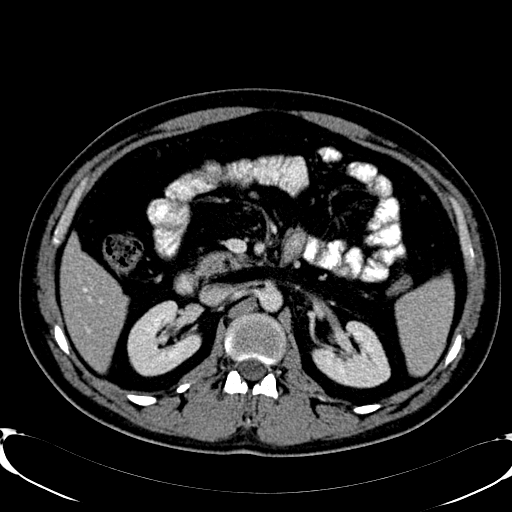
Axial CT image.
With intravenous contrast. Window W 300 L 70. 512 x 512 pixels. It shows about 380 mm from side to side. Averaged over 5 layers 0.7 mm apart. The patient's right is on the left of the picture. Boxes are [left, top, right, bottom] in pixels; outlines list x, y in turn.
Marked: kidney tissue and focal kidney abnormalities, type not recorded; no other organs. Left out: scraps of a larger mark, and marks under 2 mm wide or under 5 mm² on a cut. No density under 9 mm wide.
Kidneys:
Right kidney [126, 299, 202, 378]; the slice crosses its interpolar region. Left kidney tissue: [309, 320, 392, 389], at the level of its interpolar region.
No focal abnormality is marked in either kidney on this image.